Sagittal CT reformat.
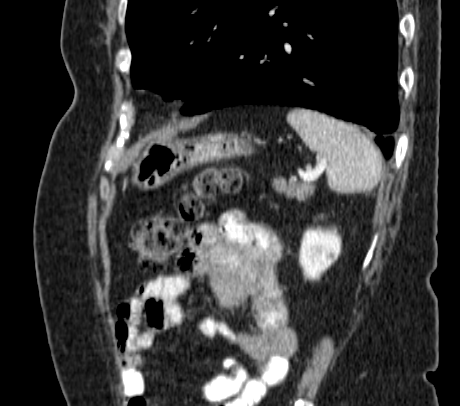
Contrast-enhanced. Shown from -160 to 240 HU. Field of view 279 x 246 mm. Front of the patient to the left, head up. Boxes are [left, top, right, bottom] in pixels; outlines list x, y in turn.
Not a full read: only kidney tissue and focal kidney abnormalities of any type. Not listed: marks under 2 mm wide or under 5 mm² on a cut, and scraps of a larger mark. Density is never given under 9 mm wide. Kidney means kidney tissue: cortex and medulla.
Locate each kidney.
Left kidney tissue: [298, 228, 342, 280].
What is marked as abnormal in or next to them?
Lesion of the left kidney, 5 mm, at [326, 252, 336, 261].